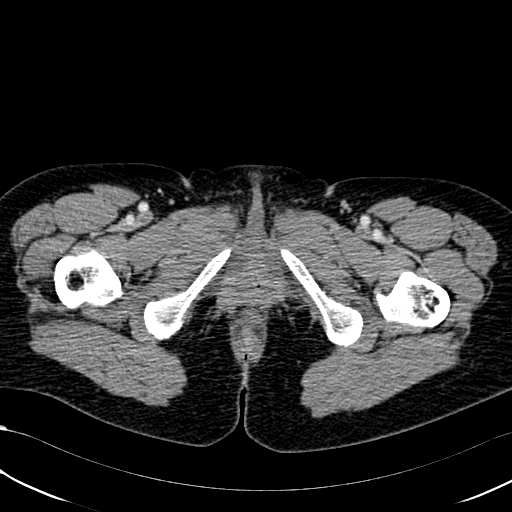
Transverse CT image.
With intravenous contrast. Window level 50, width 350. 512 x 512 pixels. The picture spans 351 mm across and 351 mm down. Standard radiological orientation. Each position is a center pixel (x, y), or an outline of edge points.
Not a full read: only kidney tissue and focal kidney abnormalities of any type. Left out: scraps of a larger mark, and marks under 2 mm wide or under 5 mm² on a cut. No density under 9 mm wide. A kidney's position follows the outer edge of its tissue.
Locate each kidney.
No kidney is on this slice, which lies roughly 22 cm below the level of the kidneys.
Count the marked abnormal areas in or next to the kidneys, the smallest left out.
None.